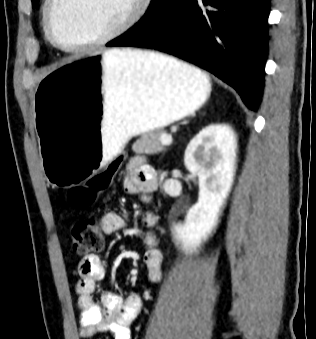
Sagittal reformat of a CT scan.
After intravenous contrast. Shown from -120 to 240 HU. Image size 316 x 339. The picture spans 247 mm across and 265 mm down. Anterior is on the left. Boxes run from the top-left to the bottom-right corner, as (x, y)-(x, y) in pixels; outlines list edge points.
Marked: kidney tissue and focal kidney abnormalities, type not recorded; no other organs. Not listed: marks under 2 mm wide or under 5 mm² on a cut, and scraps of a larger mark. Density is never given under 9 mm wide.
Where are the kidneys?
Left kidney tissue: (171, 122)-(239, 250).
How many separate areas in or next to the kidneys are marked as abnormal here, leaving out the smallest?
None.
The left kidney shows no marked focal abnormality here.